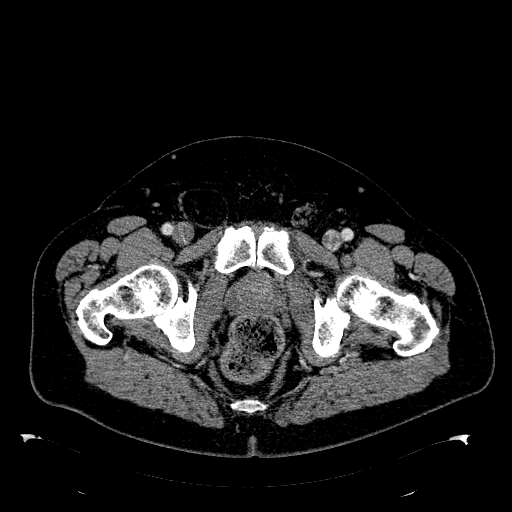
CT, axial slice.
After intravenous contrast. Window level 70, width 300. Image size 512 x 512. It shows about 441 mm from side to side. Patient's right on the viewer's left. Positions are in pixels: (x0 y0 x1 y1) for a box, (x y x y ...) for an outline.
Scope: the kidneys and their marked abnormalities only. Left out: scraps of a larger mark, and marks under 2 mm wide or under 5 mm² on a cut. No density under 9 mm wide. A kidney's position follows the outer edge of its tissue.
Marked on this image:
The slice lies below the level of the kidneys, by about 20 cm; no kidney tissue is cut.